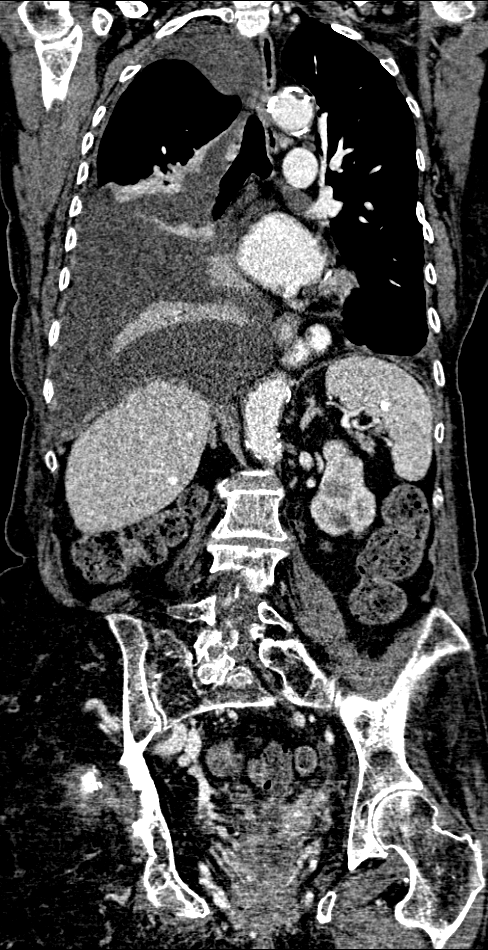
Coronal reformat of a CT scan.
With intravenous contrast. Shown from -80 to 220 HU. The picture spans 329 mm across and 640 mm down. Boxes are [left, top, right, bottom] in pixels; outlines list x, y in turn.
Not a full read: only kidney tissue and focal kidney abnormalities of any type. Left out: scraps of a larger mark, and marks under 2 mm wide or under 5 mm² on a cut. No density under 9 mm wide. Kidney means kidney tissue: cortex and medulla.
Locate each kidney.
No right kidney on this image. Left kidney tissue: outline [326, 443, 342, 443, 349, 450, 349, 452, 355, 457, 359, 458, 364, 465, 364, 483, 374, 495, 375, 516, 369, 528, 363, 533, 346, 532, 345, 531, 349, 524, 349, 522, 347, 520, 347, 516, 342, 513, 336, 515, 333, 520, 333, 522, 334, 525, 340, 531, 345, 532, 340, 535, 328, 534, 319, 527, 312, 515, 310, 505, 321, 487, 321, 479, 325, 471, 326, 462, 324, 458, 324, 447].
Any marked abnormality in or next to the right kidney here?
No.
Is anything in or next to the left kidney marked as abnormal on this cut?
Yes. 12 by 11 mm abnormality of the left kidney, lower pole, at [332, 512, 350, 532]; average density 25 HU, lower than the kidney tissue beside it (about 125 HU).